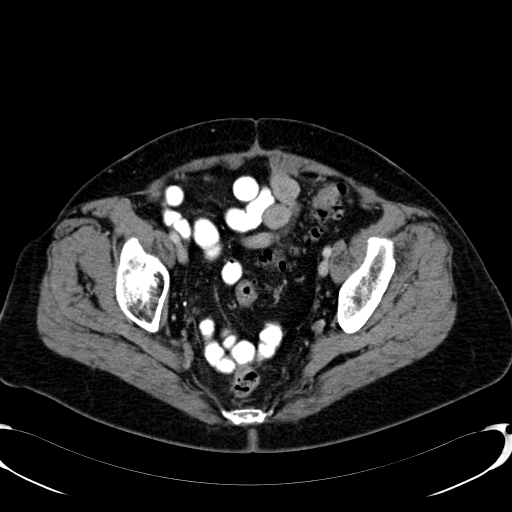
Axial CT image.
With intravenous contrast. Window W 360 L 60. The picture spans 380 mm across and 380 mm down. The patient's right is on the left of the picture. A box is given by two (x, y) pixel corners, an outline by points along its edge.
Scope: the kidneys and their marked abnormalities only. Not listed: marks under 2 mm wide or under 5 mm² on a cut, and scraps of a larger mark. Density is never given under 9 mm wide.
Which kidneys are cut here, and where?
The slice lies below the level of the kidneys, by roughly 12 cm; no kidney tissue is cut.
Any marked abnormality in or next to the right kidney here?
No.
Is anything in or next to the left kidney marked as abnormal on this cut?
No.